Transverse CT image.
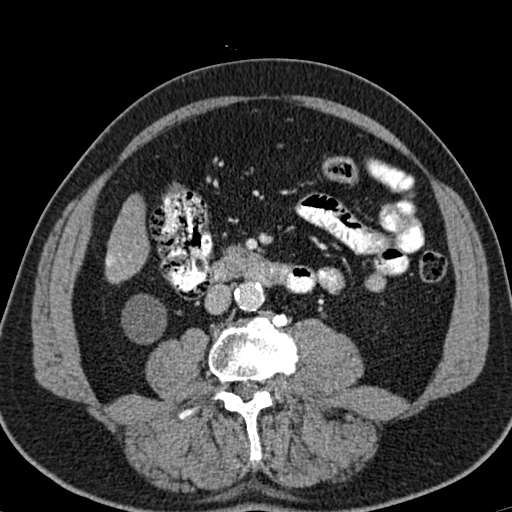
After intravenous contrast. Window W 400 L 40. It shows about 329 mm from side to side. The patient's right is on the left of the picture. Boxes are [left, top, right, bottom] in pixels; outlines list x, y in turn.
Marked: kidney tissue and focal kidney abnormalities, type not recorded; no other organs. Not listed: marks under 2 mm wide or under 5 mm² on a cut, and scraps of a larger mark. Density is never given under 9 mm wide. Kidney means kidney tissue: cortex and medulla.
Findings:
No right kidney tissue is outlined on this cut, only the abnormality. The left kidney is not seen on this cut.
- The right kidney has an abnormality of 32 x 29 mm, at [122, 294, 167, 345]; average density 10 HU, near water density.